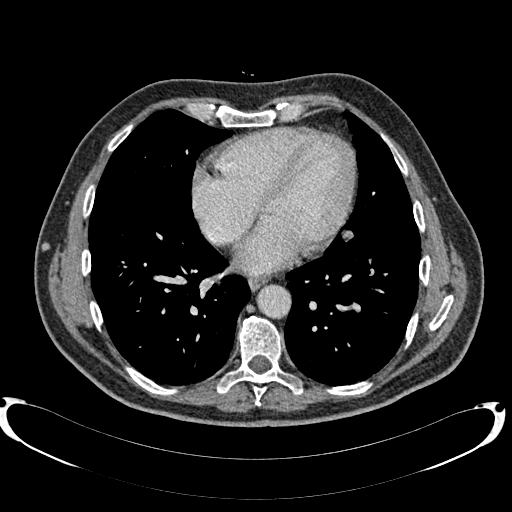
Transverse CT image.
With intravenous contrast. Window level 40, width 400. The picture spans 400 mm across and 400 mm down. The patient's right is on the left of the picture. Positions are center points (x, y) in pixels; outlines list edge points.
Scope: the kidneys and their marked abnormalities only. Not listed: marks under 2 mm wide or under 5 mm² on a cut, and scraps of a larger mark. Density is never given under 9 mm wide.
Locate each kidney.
No kidney is on this slice, which lies roughly 8 cm above the level of the kidneys.
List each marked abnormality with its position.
None.